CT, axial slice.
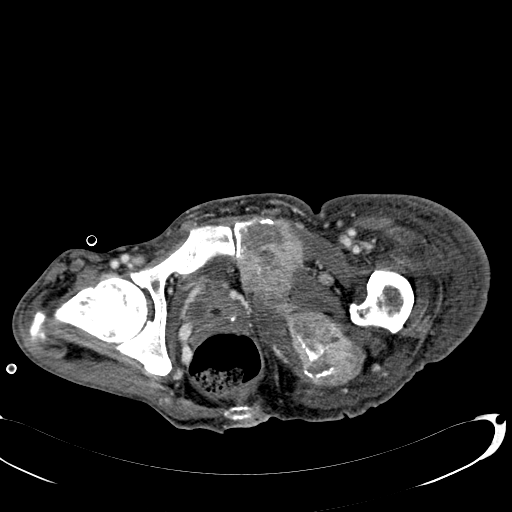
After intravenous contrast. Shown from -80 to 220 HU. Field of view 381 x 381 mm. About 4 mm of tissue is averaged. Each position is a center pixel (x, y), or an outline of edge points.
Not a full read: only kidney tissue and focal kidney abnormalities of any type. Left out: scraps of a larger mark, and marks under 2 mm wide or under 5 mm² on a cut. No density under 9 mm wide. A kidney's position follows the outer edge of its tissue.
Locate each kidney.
The slice lies below the level of the kidney, by about 14 cm; no kidney tissue is cut.
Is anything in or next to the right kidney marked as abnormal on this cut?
No.
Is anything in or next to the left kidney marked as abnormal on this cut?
No.